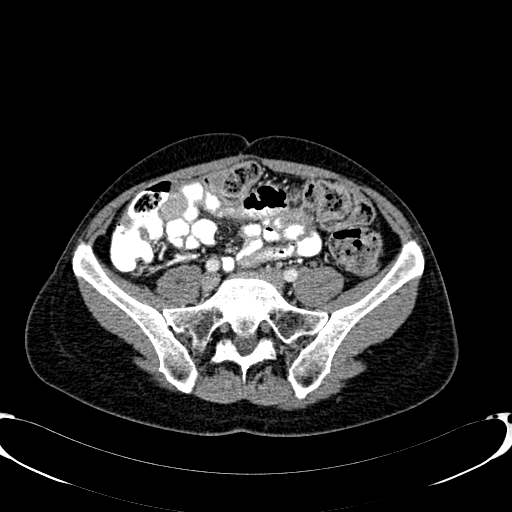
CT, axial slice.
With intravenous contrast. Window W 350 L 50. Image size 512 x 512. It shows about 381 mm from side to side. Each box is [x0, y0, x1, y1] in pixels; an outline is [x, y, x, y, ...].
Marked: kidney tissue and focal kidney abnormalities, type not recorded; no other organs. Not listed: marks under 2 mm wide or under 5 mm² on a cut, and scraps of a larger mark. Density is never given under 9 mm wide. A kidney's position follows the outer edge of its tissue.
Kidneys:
This slice is roughly 7 cm below the level of the kidneys and shows no kidney.